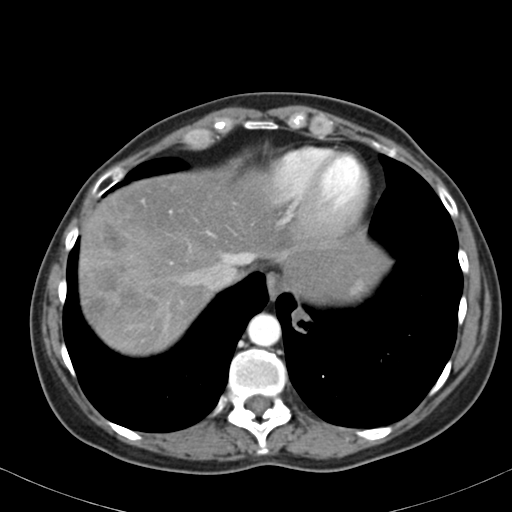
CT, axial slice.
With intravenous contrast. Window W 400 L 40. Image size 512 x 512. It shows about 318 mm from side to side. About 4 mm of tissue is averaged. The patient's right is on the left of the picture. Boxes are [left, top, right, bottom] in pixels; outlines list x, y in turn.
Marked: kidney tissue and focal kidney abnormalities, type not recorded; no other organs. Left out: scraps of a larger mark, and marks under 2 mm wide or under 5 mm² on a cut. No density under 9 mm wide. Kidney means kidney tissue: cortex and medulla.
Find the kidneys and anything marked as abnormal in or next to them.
This slice is roughly 5 cm above the level of the kidneys and shows no kidney.